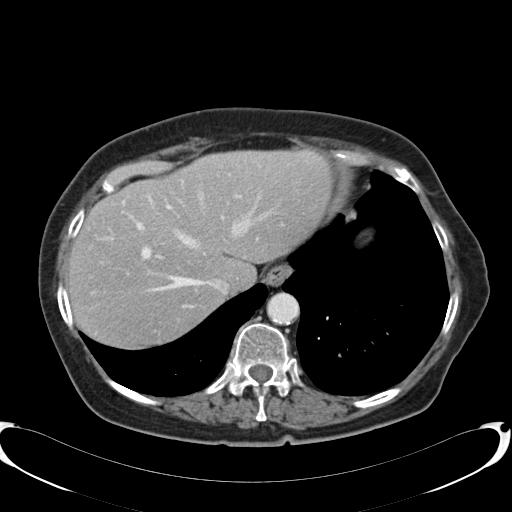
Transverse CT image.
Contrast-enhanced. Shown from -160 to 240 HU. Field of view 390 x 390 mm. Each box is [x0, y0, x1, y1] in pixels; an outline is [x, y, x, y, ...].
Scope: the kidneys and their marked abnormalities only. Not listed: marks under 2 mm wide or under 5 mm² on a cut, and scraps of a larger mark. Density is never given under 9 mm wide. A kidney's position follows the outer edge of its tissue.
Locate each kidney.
No kidney is on this slice, which lies roughly 4 cm above the level of the kidney.
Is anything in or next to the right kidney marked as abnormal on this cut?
No.
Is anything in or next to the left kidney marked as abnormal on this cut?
No.